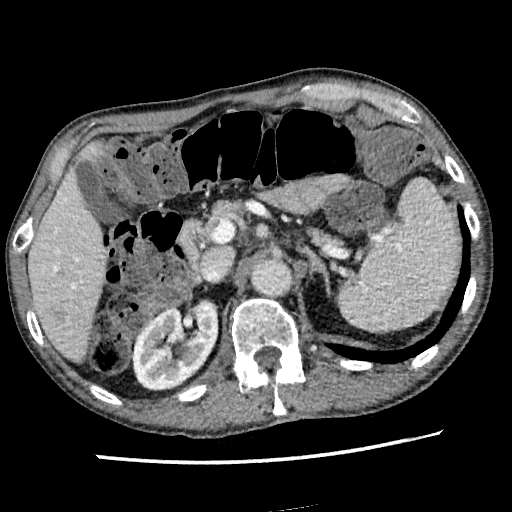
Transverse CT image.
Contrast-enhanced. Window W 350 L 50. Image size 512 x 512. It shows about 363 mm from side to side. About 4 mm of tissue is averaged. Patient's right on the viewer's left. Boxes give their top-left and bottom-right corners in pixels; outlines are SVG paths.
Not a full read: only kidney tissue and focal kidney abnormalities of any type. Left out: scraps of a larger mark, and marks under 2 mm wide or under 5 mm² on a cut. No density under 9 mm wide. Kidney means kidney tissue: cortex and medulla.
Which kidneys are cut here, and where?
Right kidney tissue: outline M205 300L208 302H212L216 306L217 310V339L212 351L210 352L209 357L206 359V361L203 363L202 367L199 370L194 372L190 377L184 379L182 382H180L178 385L174 387L166 388V390H151L145 388L138 382L137 375L135 374L134 370L133 360V351L135 349V344L137 343L138 336L140 335L142 330L148 325V323L151 320L161 315L167 310H178L179 315L181 316L182 331L171 336L170 334H167L161 341L159 347L169 348V354L171 355V359L173 361L178 360L182 356L183 344L186 341L194 339L196 336L197 330L199 329V323L197 322L196 316L197 312L194 310H196L197 306L200 303L204 302Z, at the level of its middle third. No left kidney on this image.
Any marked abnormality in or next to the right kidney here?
No. The right kidney shows no marked focal abnormality here.
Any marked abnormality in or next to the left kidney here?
No.